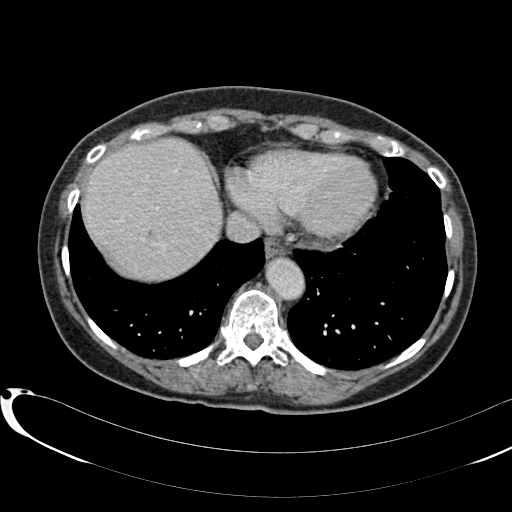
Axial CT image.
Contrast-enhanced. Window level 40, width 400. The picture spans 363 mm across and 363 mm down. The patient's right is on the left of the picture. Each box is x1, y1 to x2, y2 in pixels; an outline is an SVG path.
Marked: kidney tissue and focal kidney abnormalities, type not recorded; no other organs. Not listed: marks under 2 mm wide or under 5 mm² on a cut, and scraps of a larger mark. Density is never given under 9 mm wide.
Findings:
No kidney is on this slice, which lies about 5 cm above the level of the kidneys.